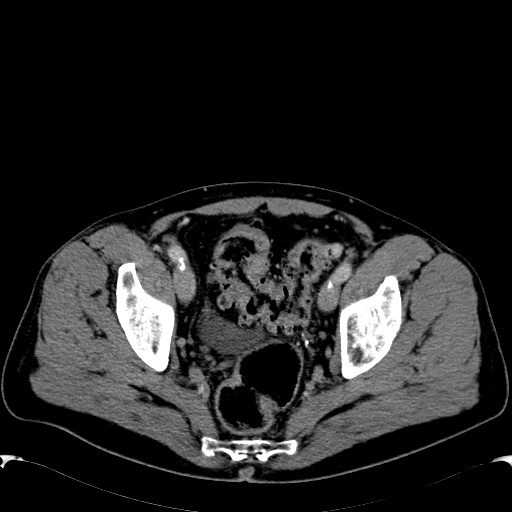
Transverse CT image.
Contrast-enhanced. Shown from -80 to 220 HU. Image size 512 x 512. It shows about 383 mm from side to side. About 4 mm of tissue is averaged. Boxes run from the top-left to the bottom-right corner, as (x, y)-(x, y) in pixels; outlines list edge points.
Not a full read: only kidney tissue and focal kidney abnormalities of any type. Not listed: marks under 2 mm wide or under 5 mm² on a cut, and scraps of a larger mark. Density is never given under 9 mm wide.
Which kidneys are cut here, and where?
No kidney is on this slice, which lies about 14 cm below the level of the kidneys.
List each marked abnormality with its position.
None.